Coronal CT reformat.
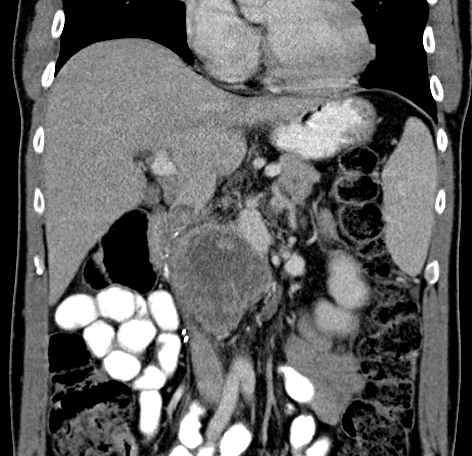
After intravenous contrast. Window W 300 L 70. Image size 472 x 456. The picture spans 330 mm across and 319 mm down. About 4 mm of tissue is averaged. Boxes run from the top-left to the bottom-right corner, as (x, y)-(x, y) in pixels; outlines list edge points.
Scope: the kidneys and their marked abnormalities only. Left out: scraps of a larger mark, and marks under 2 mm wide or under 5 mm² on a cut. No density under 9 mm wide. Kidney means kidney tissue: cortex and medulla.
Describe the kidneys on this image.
The right kidney is not seen on this cut. Left kidney tissue: outline (335, 251) (347, 252) (361, 263) (362, 274) (371, 288) (370, 302) (364, 307) (360, 308) (355, 313) (355, 316) (358, 320) (357, 331) (346, 338) (334, 337) (328, 332) (319, 328) (314, 321) (314, 308) (319, 301) (324, 300) (332, 304) (336, 303) (335, 300) (328, 290) (328, 262) (330, 260) (331, 253).
No focal lesion is recorded in the left kidney on this cut.